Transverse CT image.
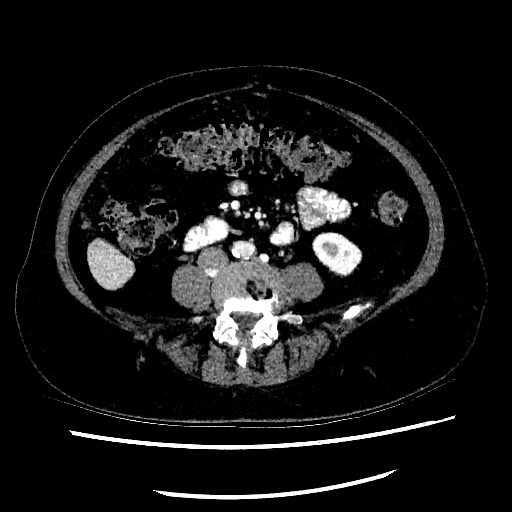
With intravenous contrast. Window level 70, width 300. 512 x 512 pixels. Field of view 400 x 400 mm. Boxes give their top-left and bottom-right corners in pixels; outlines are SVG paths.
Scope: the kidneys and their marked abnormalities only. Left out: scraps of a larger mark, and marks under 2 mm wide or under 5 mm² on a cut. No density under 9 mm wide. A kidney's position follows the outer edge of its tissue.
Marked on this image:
The right kidney is not seen on this cut. Left kidney tissue: x1=312 y1=231 x2=363 y2=276, at the level of its lower third.
No focal lesion is recorded in the left kidney on this cut.